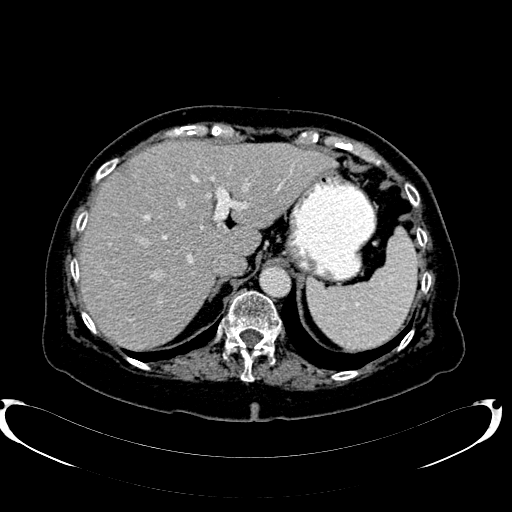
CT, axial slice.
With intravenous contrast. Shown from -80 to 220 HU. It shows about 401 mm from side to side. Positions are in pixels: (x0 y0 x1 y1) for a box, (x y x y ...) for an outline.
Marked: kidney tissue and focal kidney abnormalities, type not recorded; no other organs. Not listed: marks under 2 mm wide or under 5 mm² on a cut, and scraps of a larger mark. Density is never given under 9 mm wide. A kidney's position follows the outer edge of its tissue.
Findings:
No kidney is on this slice, which lies less than 3 cm above the level of the kidneys.